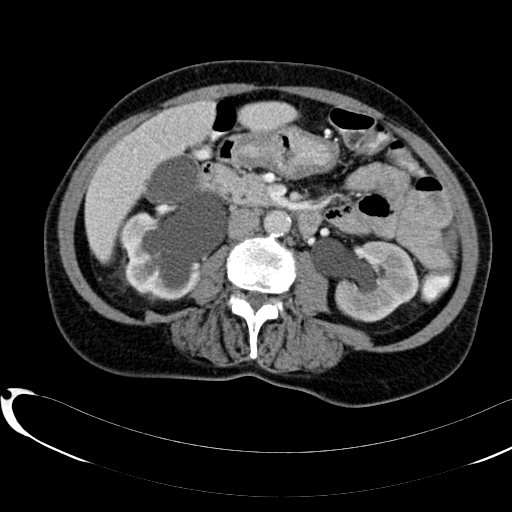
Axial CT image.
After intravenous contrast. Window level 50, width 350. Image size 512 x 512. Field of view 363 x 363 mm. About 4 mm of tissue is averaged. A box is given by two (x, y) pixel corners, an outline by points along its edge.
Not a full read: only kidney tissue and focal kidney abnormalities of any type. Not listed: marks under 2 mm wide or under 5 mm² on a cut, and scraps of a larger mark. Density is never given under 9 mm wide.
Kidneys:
Right kidney (119, 212)-(201, 303). Left kidney tissue: (334, 239)-(421, 324).
No focal abnormality is marked in either kidney on this image.